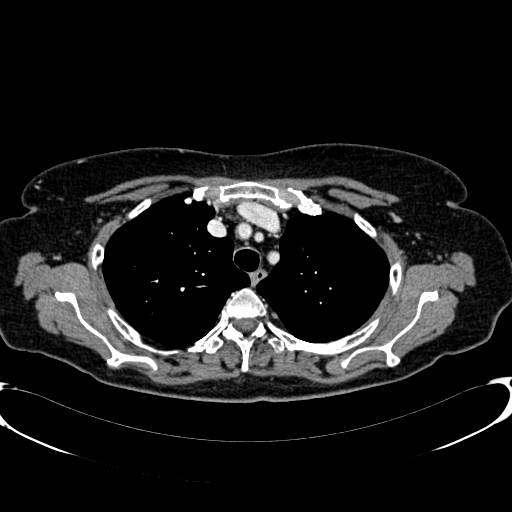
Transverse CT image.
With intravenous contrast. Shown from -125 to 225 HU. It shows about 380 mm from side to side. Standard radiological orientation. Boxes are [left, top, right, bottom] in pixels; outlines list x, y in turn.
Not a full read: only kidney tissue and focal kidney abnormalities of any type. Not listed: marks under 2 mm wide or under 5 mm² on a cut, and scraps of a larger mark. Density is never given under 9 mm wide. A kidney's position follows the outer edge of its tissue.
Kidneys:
No kidney is on this slice, which lies about 22 cm above the level of the kidney.